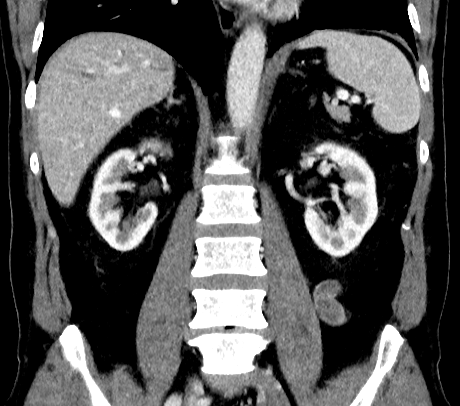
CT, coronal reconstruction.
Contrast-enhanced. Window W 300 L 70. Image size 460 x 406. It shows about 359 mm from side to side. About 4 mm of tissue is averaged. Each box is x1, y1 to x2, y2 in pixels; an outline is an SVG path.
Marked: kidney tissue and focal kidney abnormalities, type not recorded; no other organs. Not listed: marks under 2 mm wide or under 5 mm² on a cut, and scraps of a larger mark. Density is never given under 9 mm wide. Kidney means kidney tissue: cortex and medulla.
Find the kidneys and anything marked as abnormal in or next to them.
Right kidney tissue: in two parts, outline M120 149L133 150L136 153V156L133 161V170L123 177L122 187L115 195L117 197L116 207L120 210V224L121 225L124 221L134 217L138 209L148 202H153L157 207V216L143 241L135 249L128 252H120L110 246L96 230L89 215V205L96 175L104 161L110 155Z and outline M146 141H156L158 142L160 145L159 152L153 153L150 150L148 149L142 152L140 150V146L142 143Z. Left kidney tissue: outline M325 142L334 143L349 148L359 154L366 161L374 174L375 189L378 203V213L376 215L374 224L362 238L360 244L347 255L338 258L332 257L321 250L315 244L305 224V210L307 206H311L317 210L323 219L330 226L334 228L337 226L338 220L342 212L347 209L348 198L344 192V181L337 170L334 168L332 161L327 156L314 152V148L317 145Z.
No focal lesion is recorded in either kidney on this cut.